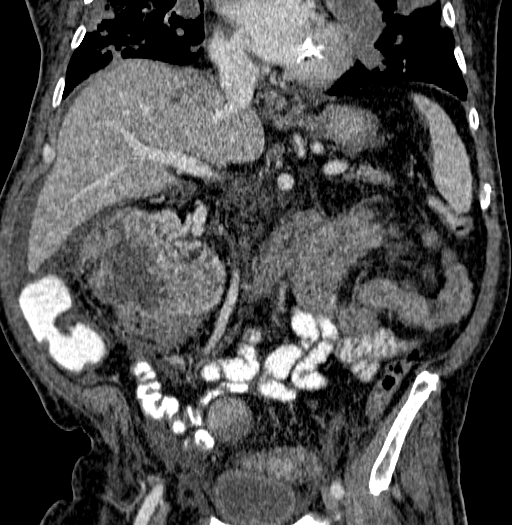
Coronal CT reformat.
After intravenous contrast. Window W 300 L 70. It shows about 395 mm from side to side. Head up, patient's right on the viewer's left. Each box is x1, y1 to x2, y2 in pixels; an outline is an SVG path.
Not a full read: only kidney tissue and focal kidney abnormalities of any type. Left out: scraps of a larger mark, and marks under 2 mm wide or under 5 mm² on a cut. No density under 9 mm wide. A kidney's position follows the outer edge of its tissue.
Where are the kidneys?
Right kidney tissue: in two parts, outline M158 210H172L176 214L180 222L181 226L180 232L195 239L200 243H203L205 247H201L199 249H181L178 252L175 251L179 244L170 235L171 232L170 231L169 230H161L149 219L151 215Z and outline M199 253H216L224 265V270L217 267L212 261H210L208 259H198L197 257L201 255Z. No left kidney on this image.
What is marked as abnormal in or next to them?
The right kidney has a focal abnormality of 118 x 94 mm, outline M121 208H136L149 216V218L155 222V224L161 229L170 230L172 232L171 235L178 243H180L176 249L179 253L178 257L180 259H209L222 269L225 281L222 283V286L224 288L222 293V299L218 305L219 307L215 311H211L209 313L210 319L199 324L200 328L197 330L202 334L189 335V338L186 340L187 342L181 346H175L173 348H163L161 346H142L152 344L154 342L153 341L157 339L151 336H145L143 334L129 335L114 331H117L121 328L118 325H121L123 322L119 317H116L114 315V311L108 305H103L96 301L95 295L91 288V281L89 279L90 273L96 269L94 265L96 264H85L82 261L80 258L81 254L77 252L80 248L79 243L87 238V232L89 230L102 228L100 227L102 225L98 222L105 220L107 216Z; mean about 45 HU, hypodense to the adjacent parenchyma (80 HU).